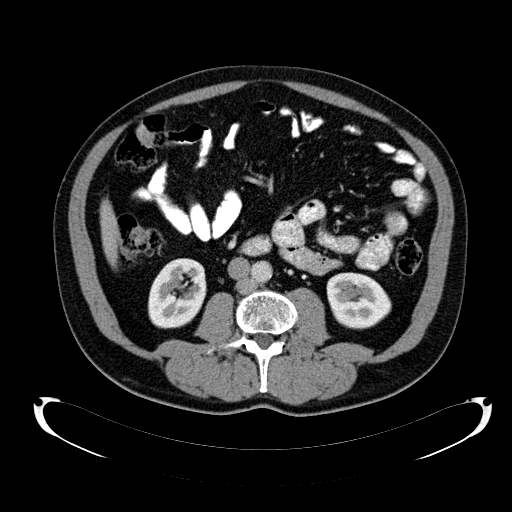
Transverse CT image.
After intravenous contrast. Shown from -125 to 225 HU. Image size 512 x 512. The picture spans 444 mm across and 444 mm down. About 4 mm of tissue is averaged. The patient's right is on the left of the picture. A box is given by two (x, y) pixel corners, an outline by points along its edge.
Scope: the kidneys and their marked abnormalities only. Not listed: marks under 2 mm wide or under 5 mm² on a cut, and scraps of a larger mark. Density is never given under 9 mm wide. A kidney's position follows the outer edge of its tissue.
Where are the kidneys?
The right renal parenchyma is at (146, 256)-(208, 330). Left kidney tissue: (324, 271)-(392, 330); the slice crosses its lower third.
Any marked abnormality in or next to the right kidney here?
No. No focal abnormality is marked in the right kidney on this image.
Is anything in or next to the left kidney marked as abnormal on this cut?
No. The left kidney shows no marked focal abnormality here.